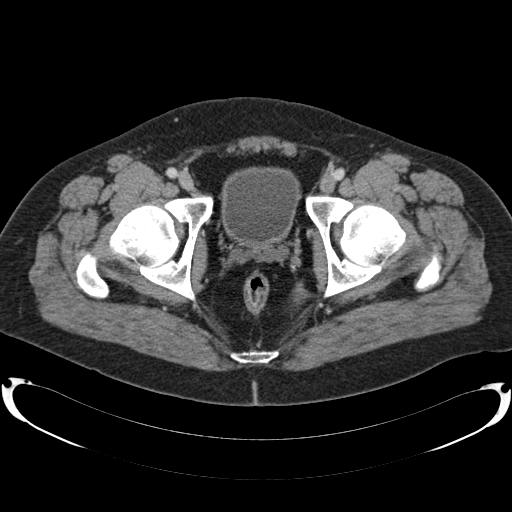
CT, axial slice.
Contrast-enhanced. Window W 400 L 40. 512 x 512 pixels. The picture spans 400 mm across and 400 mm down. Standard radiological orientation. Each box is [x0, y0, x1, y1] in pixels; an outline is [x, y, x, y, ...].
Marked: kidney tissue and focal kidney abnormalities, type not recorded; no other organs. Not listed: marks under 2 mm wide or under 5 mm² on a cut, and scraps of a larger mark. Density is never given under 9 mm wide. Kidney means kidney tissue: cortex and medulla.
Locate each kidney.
No kidney is on this slice, which lies roughly 19 cm below the level of the kidneys.
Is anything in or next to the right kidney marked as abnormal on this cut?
No.
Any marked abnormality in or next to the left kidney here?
No.